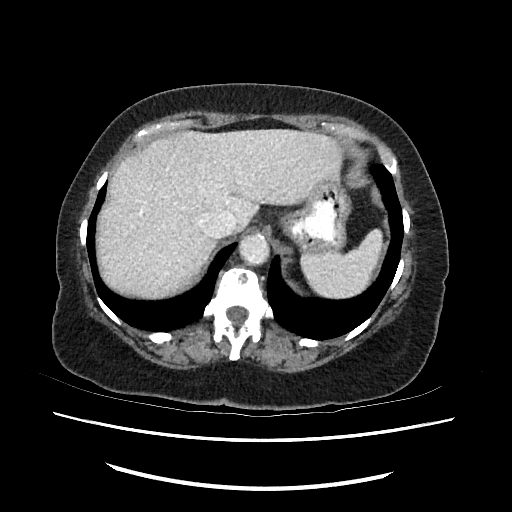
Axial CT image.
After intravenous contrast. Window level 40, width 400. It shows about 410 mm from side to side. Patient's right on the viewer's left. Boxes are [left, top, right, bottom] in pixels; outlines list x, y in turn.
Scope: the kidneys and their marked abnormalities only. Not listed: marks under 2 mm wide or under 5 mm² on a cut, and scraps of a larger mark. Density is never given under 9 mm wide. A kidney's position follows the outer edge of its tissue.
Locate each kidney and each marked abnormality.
The slice lies above the level of the kidneys, by less than 3 cm; no kidney tissue is cut.